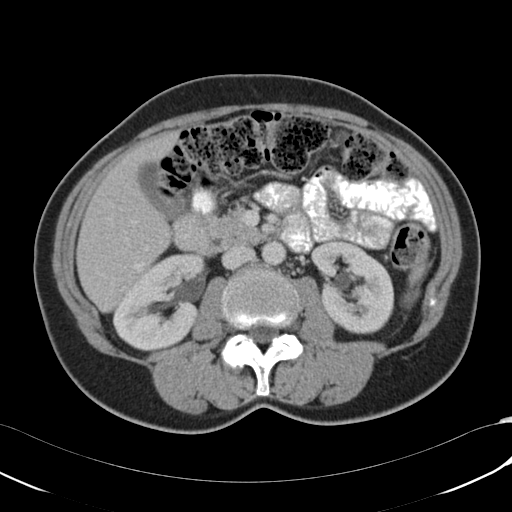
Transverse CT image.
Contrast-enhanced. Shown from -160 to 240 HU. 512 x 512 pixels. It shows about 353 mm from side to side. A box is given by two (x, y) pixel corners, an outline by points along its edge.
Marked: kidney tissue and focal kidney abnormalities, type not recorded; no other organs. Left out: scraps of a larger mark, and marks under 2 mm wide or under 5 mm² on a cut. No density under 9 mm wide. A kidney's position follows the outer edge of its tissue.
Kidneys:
Right kidney (112, 254)-(206, 352); the slice crosses its interpolar region. The left renal parenchyma is at (310, 240)-(396, 335).
No focal lesion is recorded in either kidney on this cut.